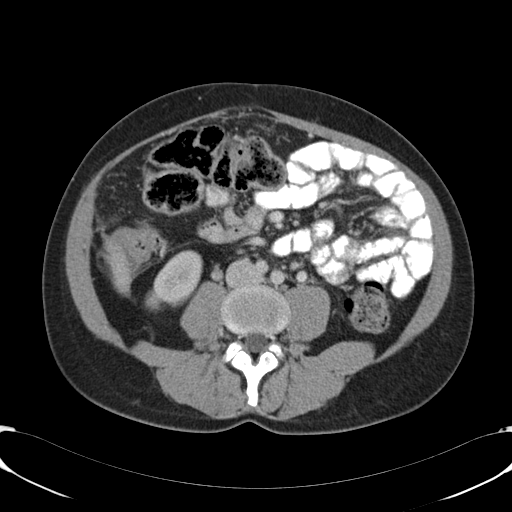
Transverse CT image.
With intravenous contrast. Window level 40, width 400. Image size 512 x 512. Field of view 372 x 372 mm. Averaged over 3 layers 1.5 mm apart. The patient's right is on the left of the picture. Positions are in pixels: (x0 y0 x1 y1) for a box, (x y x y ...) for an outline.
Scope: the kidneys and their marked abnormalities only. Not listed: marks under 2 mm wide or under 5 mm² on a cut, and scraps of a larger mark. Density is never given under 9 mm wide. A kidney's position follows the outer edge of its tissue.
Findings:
Right kidney tissue: (142 248 205 311); the slice crosses its lower pole. The left kidney is not seen on this cut.
No focal abnormality is marked in the right kidney on this image.